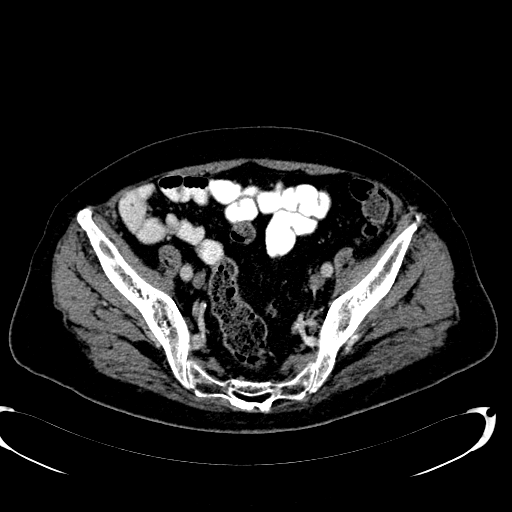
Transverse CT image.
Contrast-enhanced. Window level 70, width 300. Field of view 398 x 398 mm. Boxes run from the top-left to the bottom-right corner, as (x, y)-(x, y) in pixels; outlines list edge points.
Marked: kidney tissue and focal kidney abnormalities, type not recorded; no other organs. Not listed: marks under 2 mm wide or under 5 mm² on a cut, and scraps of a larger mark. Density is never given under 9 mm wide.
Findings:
The slice lies below the level of the kidneys, by about 12 cm; no kidney tissue is cut.